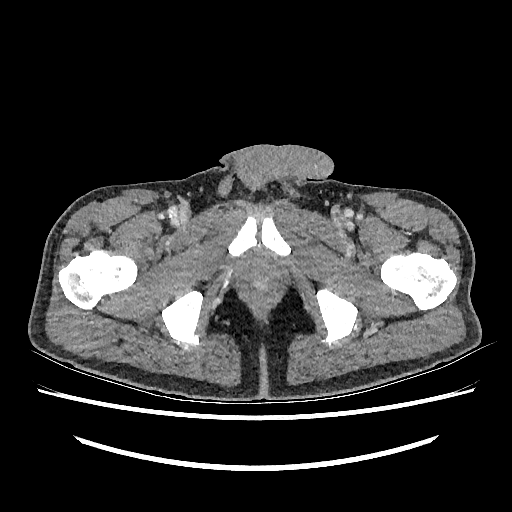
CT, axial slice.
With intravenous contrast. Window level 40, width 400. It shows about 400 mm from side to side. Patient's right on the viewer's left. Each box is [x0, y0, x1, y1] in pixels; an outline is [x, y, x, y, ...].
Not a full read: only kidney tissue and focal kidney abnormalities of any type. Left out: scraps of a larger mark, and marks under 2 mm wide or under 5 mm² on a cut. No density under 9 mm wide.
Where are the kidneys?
This slice is roughly 21 cm below the level of the kidneys and shows no kidney.
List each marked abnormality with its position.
None.